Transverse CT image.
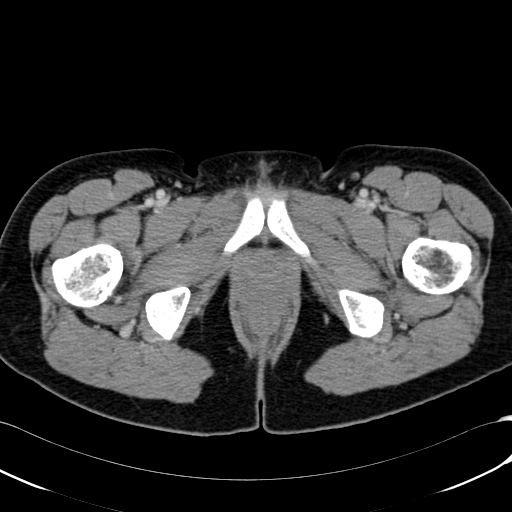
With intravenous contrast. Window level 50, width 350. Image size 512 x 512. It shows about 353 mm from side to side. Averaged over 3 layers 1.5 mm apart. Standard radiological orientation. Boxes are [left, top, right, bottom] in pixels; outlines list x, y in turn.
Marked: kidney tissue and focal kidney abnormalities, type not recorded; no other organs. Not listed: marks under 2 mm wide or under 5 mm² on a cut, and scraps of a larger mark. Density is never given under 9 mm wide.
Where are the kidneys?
No kidney is on this slice, which lies roughly 21 cm below the level of the kidneys.
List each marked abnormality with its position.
None.